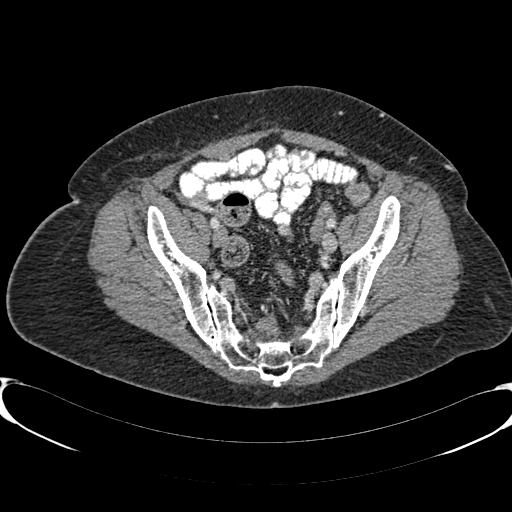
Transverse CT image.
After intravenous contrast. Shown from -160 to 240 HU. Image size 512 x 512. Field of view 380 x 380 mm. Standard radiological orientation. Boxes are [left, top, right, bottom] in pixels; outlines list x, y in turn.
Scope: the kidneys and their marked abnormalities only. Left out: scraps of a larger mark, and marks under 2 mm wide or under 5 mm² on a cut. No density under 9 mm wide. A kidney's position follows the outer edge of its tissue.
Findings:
The slice lies below the level of the kidneys, by about 10 cm; no kidney tissue is cut.